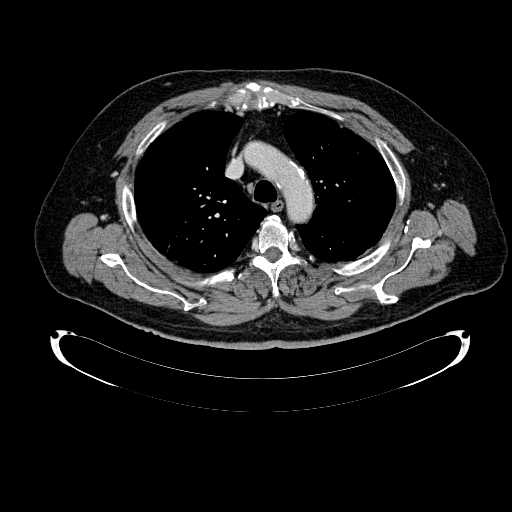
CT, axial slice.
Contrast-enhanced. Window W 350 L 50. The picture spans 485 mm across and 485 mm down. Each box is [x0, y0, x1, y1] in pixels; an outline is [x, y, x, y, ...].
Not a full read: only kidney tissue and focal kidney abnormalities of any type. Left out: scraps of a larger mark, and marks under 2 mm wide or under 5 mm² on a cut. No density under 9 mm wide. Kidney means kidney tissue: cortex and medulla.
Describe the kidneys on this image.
The slice lies above the level of the kidneys, by roughly 20 cm; no kidney tissue is cut.